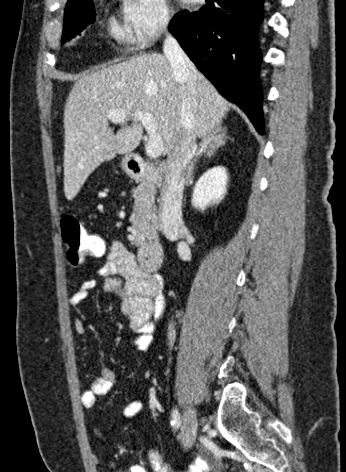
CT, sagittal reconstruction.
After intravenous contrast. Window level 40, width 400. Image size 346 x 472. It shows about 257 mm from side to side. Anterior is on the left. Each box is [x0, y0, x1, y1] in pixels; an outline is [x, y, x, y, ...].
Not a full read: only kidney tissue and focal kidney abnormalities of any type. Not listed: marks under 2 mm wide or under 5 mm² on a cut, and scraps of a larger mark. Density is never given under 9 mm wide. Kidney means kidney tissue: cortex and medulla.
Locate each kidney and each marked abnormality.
Right kidney [190, 163, 232, 212].
No focal abnormality is marked in the right kidney on this image.